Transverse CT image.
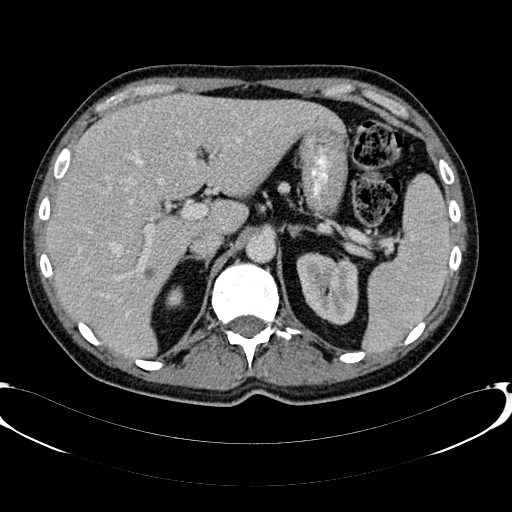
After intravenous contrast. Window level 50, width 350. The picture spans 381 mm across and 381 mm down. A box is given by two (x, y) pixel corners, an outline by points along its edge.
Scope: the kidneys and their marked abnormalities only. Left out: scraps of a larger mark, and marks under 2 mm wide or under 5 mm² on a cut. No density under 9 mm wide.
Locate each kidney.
Right kidney tissue: outline (176, 286) (183, 286) (184, 289) (183, 302) (179, 306) (177, 306) (176, 308) (167, 309) (165, 308) (164, 304) (165, 297), at the level of its upper third. Left kidney tissue: outline (305, 254) (323, 255) (324, 257) (331, 258) (336, 262) (344, 261) (345, 259) (348, 259) (356, 266) (357, 304) (355, 314) (353, 315) (351, 321) (349, 321) (348, 323) (344, 325) (338, 325) (331, 323) (328, 320) (325, 320) (324, 318) (318, 316) (306, 302) (304, 293) (302, 292) (300, 276) (298, 275) (297, 271) (298, 258), at the level of its upper third.
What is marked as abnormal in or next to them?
No focal abnormality is marked in either kidney on this image.